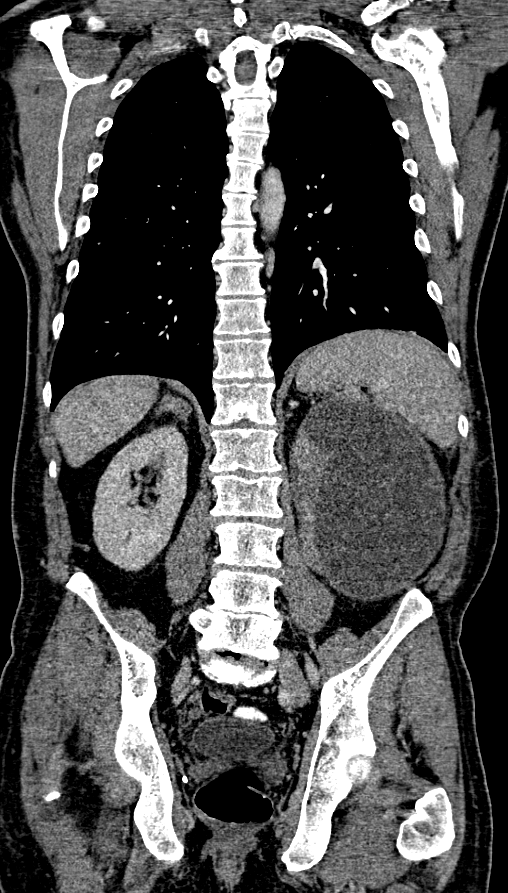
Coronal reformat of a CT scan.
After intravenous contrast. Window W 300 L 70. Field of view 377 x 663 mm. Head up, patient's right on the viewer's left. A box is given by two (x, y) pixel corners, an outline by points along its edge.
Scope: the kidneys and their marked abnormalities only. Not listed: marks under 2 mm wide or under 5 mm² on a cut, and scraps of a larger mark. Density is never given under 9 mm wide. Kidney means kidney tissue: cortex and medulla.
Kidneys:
Right kidney (91, 425)-(191, 572). Left kidney tissue: in two parts, outline (302, 429) (304, 438) (326, 455) (324, 478) (318, 495) (314, 501) (312, 509) (313, 521) (318, 531) (314, 542) (319, 551) (317, 562) (322, 567) (319, 571) (314, 571) (311, 568) (302, 549) (301, 530) (297, 505) (290, 491) (288, 459) and outline (407, 424) (410, 424) (429, 444) (433, 461) (430, 460) (427, 453) (417, 439) (409, 431).
[{"finding": "lesion", "kidney": "left", "size": "150 by 112 mm", "density": "mean about 10 HU, hypodense to the adjacent parenchyma (60 HU)", "location": "outline (322, 405) (365, 406) (384, 410) (402, 418) (407, 422) (409, 430) (424, 447) (440, 476) (441, 482) (444, 487) (446, 508) (445, 534) (441, 546) (438, 554) (429, 569) (411, 585) (403, 587) (403, 590) (397, 594) (375, 600) (355, 598) (334, 590) (323, 580) (325, 577) (323, 576) (318, 575) (316, 572) (320, 570) (322, 568) (316, 561) (319, 553) (314, 543) (314, 539) (318, 532) (313, 523) (312, 507) (324, 476) (326, 457) (316, 447) (305, 441) (303, 436) (303, 427) (310, 413) (314, 409)"}]
The right kidney shows no marked lesion here.